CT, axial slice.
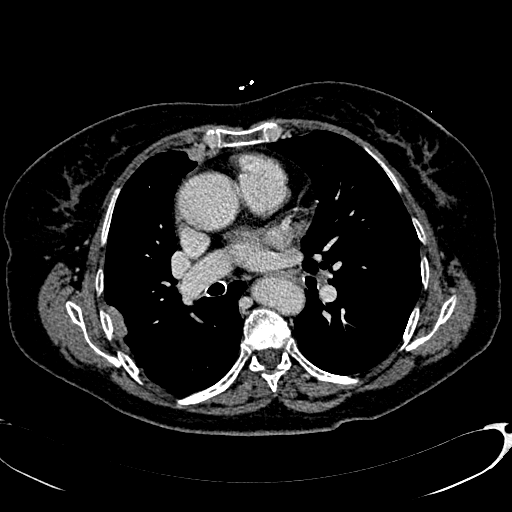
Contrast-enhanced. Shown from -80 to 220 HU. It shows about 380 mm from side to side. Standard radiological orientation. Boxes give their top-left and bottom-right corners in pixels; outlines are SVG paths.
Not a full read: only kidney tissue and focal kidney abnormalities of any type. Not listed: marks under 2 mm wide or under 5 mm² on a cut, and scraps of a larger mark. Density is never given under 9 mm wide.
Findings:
This slice is about 14 cm above the level of the kidneys and shows no kidney.